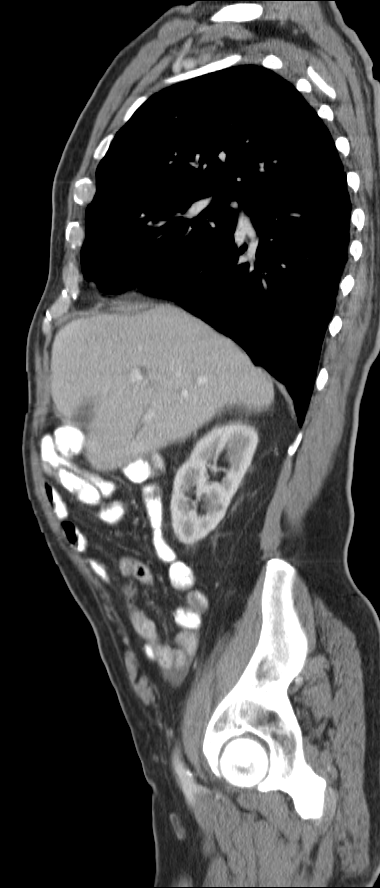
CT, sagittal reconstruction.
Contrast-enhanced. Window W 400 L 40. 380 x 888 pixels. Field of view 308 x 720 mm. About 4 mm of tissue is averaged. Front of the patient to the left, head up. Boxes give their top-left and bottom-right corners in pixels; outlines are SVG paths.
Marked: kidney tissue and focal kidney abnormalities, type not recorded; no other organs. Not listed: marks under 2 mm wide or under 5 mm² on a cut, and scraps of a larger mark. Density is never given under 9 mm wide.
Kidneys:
Right kidney tissue: outline M230 422L250 423L257 430L258 444L248 466L246 474L238 487L226 513L216 529L195 542L191 544H185L175 537L176 534L172 528L171 495L174 488V478L177 475L178 470L194 445L215 426Z.
No focal abnormality is marked in the right kidney on this image.